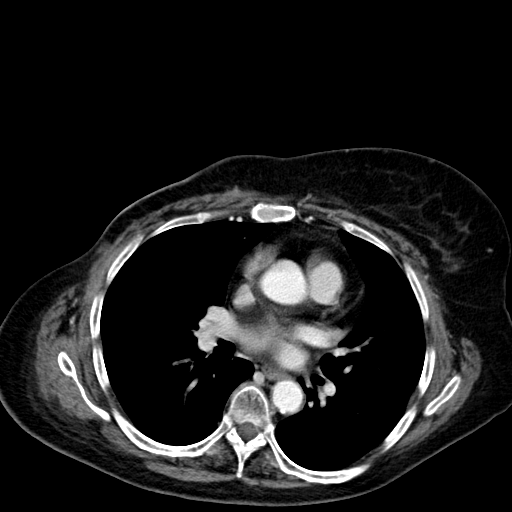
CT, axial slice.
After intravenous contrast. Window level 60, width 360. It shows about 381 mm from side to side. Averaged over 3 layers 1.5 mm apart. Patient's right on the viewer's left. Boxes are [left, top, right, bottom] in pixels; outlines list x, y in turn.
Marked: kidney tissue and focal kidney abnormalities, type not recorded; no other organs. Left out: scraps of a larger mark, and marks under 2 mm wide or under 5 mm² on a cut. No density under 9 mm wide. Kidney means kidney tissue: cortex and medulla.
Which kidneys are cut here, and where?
No kidney is on this slice, which lies roughly 10 cm above the level of the kidneys.
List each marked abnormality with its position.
None.